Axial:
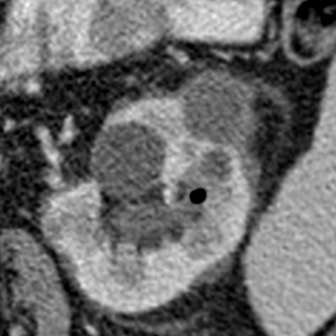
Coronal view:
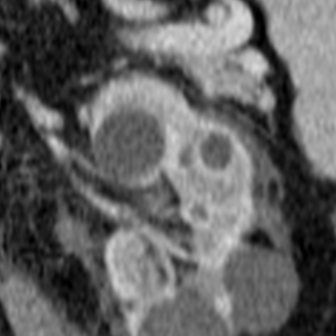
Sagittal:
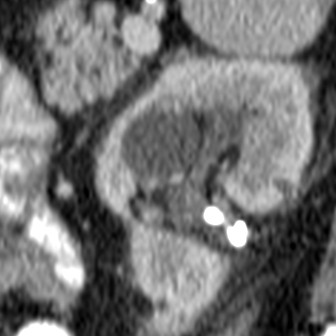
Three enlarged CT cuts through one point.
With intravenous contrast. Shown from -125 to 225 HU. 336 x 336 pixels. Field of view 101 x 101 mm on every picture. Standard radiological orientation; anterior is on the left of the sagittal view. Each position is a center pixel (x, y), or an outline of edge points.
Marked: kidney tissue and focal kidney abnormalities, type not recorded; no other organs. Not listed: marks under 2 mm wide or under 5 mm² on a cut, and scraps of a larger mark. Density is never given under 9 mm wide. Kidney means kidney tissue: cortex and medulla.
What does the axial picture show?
Left kidney tissue: outline (139, 92) (156, 92) (160, 95) (180, 93) (180, 108) (183, 113) (184, 125) (194, 138) (212, 145) (212, 149) (203, 155) (200, 162) (201, 171) (206, 178) (217, 178) (222, 181) (232, 175) (232, 160) (229, 154) (220, 148) (221, 144) (231, 144) (233, 146) (238, 144) (246, 145) (252, 159) (257, 164) (257, 217) (246, 237) (228, 255) (225, 255) (205, 272) (202, 272) (182, 295) (179, 295) (165, 306) (153, 312) (116, 312) (113, 309) (105, 309) (98, 303) (87, 303) (86, 299) (81, 297) (75, 288) (75, 283) (67, 269) (66, 262) (41, 240) (41, 201) (55, 187) (67, 181) (76, 178) (85, 180) (92, 177) (103, 196) (101, 202) (103, 204) (103, 219) (106, 224) (106, 237) (108, 240) (123, 238) (140, 249) (150, 249) (163, 236) (172, 221) (172, 211) (166, 202) (165, 194) (156, 188) (163, 173) (163, 163) (166, 159) (166, 143) (155, 134) (155, 129) (150, 124) (144, 124) (139, 121) (131, 123) (125, 121) (117, 121) (112, 124) (105, 123) (107, 115) (121, 98) (127, 95) (136, 95).
The left kidney has an abnormality of 25 by 24 mm, anterior part, at center (127, 161); average density 0 HU, close to water in density. The left kidney has an abnormality of 26 by 23 mm, anterolateral part, at center (218, 107); average density 15 HU, near water density. The left kidney has an abnormality of 11 by 10 mm, at center (216, 163); average density 0 HU, near water density.
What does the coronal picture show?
Left kidney tissue: outline (140, 69) (154, 74) (167, 84) (178, 89) (201, 117) (212, 119) (220, 124) (245, 124) (249, 127) (250, 137) (258, 150) (257, 196) (260, 212) (246, 230) (251, 236) (244, 241) (247, 243) (247, 248) (231, 256) (221, 276) (225, 293) (232, 300) (232, 312) (228, 317) (224, 317) (213, 299) (205, 298) (198, 293) (180, 293) (149, 308) (138, 325) (137, 335) (115, 335) (112, 325) (120, 322) (124, 317) (124, 314) (110, 281) (107, 262) (104, 257) (107, 240) (114, 231) (145, 222) (155, 225) (150, 235) (154, 242) (182, 243) (187, 240) (185, 230) (194, 225) (191, 220) (193, 218) (204, 219) (209, 215) (205, 209) (196, 206) (190, 211) (192, 218) (190, 220) (182, 218) (175, 211) (175, 197) (171, 181) (149, 173) (149, 169) (159, 157) (165, 141) (160, 118) (152, 110) (144, 109) (136, 104) (120, 104) (115, 107) (97, 132) (93, 133) (91, 130) (92, 112) (98, 96) (99, 85) (108, 75) (partly outside the picture).
The left kidney has an abnormality of 21 by 9 mm, medial lower pole, outline (83, 238) (93, 238) (97, 243) (102, 245) (97, 251) (97, 255) (101, 260) (101, 264) (103, 266) (106, 266) (109, 271) (109, 280) (113, 284) (113, 296) (116, 299) (115, 302) (101, 303) (97, 300) (95, 296) (94, 281) (89, 276) (88, 272) (81, 262) (81, 255) (78, 245) (79, 240).
The left kidney has an abnormality of 23 by 21 mm, medial part, at center (127, 141).
Abnormality of the left kidney, outline (243, 248) (271, 248) (283, 254) (291, 259) (300, 279) (300, 292) (294, 311) (276, 332) (269, 335) (251, 335) (243, 328) (238, 328) (234, 335) (137, 335) (138, 324) (145, 310) (165, 298) (173, 297) (178, 293) (200, 293) (205, 297) (213, 298) (223, 314) (227, 317) (232, 310) (232, 304) (231, 300) (224, 293) (221, 274) (228, 258); partly outside the picture.
6 by 4 mm abnormality of the left kidney, at center (199, 212).
Abnormality of the left kidney, 11 by 4 mm, at center (211, 190).
Left renal abnormality, at center (216, 151); seen only at its margin on this cut.
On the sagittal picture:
Left kidney tissue: outline (194, 54) (235, 54) (276, 59) (307, 70) (314, 87) (312, 101) (312, 127) (314, 130) (312, 136) (312, 151) (306, 162) (303, 177) (297, 186) (285, 179) (277, 179) (274, 182) (278, 191) (288, 195) (280, 208) (266, 218) (253, 218) (232, 202) (223, 183) (224, 175) (230, 171) (241, 152) (243, 131) (249, 126) (254, 117) (252, 115) (241, 114) (232, 109) (209, 109) (198, 114) (179, 104) (156, 104) (138, 112) (129, 124) (121, 146) (121, 151) (128, 166) (135, 173) (139, 174) (139, 179) (135, 183) (134, 196) (127, 201) (134, 206) (136, 214) (142, 219) (151, 221) (161, 228) (173, 229) (174, 235) (177, 238) (187, 238) (207, 248) (214, 249) (220, 258) (225, 258) (235, 263) (237, 271) (221, 299) (191, 327) (185, 335) (130, 335) (148, 314) (132, 281) (131, 266) (126, 255) (125, 229) (110, 211) (106, 203) (102, 187) (92, 172) (89, 151) (91, 145) (104, 131) (104, 125) (112, 123) (128, 108) (144, 92) (159, 70) (176, 60) (184, 59).
The left kidney has an abnormality of 26 by 22 mm, anterior part, at center (160, 141). The left kidney has an abnormality of 7 by 5 mm, posterior mid portion, at center (283, 186).
Axial center (127, 161), coronal center (127, 141) and sagittal center (160, 141) show the same abnormality: left kidney, anterior mid portion, 23 x 24 x 23 mm (transverse x AP x craniocaudal).